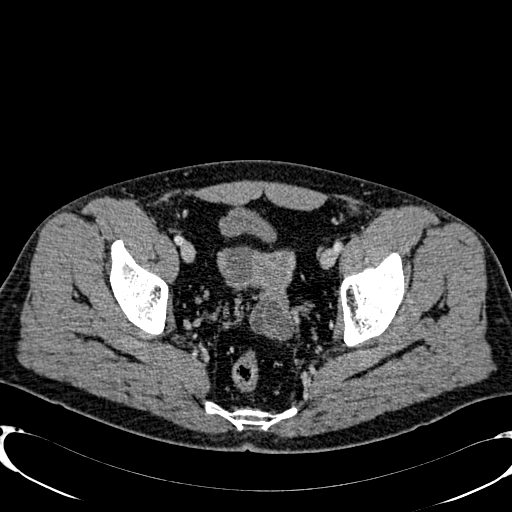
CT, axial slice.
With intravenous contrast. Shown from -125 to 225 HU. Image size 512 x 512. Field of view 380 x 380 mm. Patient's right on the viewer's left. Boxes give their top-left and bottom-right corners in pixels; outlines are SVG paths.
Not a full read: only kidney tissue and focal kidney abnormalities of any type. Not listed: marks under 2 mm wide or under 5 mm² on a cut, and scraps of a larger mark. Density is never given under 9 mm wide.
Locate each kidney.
The slice lies below the level of the kidneys, by about 19 cm; no kidney tissue is cut.
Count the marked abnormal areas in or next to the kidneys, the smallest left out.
None.